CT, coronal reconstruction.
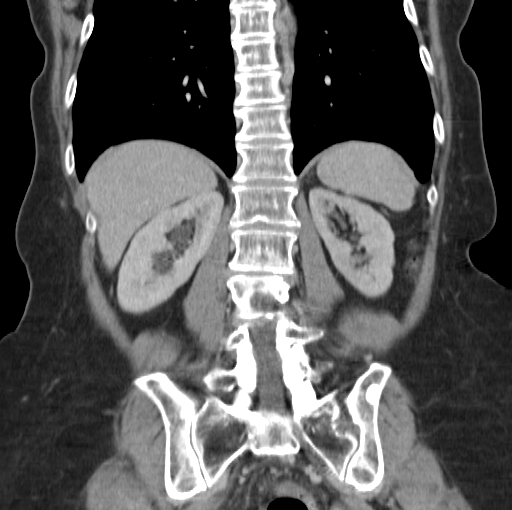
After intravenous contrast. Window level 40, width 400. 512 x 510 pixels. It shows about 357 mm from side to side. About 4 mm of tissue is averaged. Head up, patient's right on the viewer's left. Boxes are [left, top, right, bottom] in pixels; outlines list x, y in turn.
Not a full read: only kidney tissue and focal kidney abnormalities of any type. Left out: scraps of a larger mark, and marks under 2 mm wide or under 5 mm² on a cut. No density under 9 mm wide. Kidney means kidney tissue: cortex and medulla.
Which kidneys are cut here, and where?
The right renal parenchyma is at [116, 189, 226, 314]. Left kidney [307, 185, 396, 299].
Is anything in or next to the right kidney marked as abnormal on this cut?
No. No focal abnormality is marked in the right kidney on this image.
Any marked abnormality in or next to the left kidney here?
No. No focal abnormality is marked in the left kidney on this image.